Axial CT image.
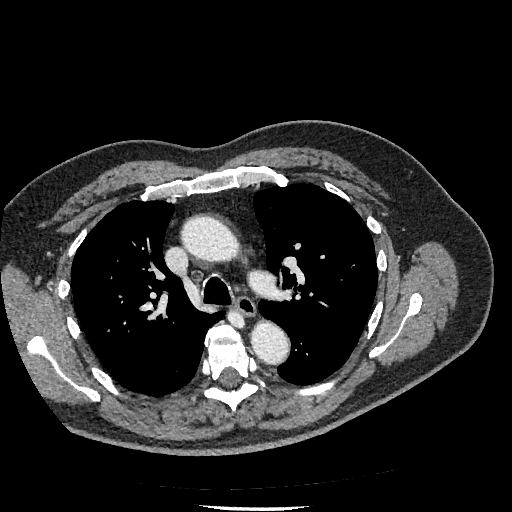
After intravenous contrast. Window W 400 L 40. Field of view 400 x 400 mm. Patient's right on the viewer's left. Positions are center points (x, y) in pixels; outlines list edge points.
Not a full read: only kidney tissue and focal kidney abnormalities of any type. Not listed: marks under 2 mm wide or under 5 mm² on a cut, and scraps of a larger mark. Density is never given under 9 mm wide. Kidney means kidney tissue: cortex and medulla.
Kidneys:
The slice lies above the level of the kidney, by about 15 cm; no kidney tissue is cut.